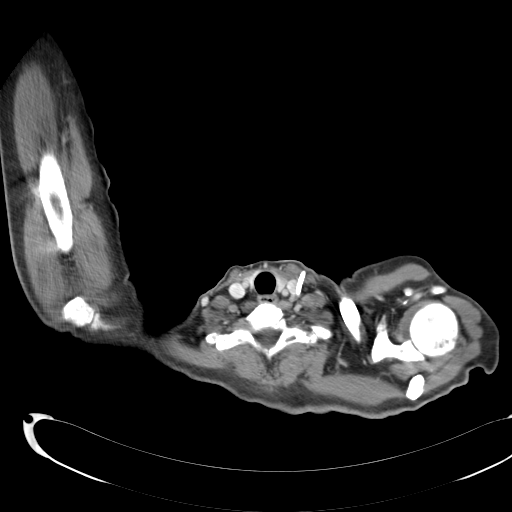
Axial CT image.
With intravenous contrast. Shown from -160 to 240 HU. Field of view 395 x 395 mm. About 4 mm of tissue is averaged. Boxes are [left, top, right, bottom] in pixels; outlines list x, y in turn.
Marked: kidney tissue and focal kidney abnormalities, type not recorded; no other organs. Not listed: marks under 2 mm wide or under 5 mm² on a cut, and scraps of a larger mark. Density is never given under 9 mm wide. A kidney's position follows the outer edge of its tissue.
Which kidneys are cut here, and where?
This slice is roughly 23 cm above the level of the kidneys and shows no kidney.
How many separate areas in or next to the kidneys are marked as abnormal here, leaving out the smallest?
None.